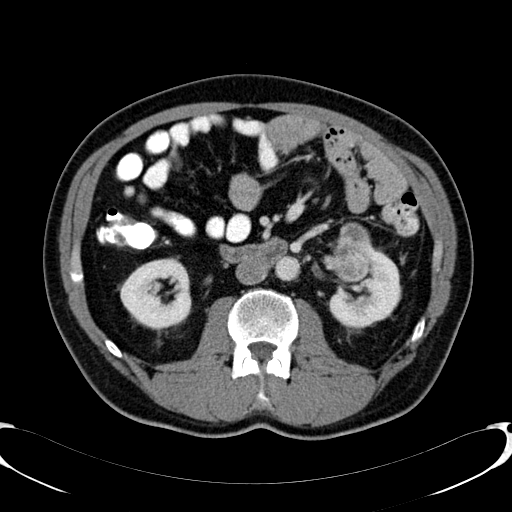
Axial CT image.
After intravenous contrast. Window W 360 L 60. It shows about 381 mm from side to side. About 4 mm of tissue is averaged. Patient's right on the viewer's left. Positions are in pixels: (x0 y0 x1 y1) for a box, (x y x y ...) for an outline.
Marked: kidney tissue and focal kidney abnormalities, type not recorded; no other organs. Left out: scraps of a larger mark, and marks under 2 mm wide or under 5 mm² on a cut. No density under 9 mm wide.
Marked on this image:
Right kidney (118 257 193 332). Left kidney tissue: in two parts, (323 250 349 285) and outline (371 246 381 254 389 258 395 264 400 277 400 300 397 307 392 313 380 322 370 326 345 325 336 320 333 316 330 309 330 300 338 291 346 297 356 301 368 300 372 296 372 294 366 285 366 280 371 276 368 273).
- 44 x 31 mm lesion of the left kidney, anterior part, outline (347 223 359 224 369 233 371 240 371 254 368 266 368 273 364 279 358 282 348 282 343 280 335 272 332 263 334 247 337 244 337 240 340 235 342 227); attenuation near 90 HU, lower than the kidney tissue beside it (about 130 HU).
The right kidney shows no marked lesion here.